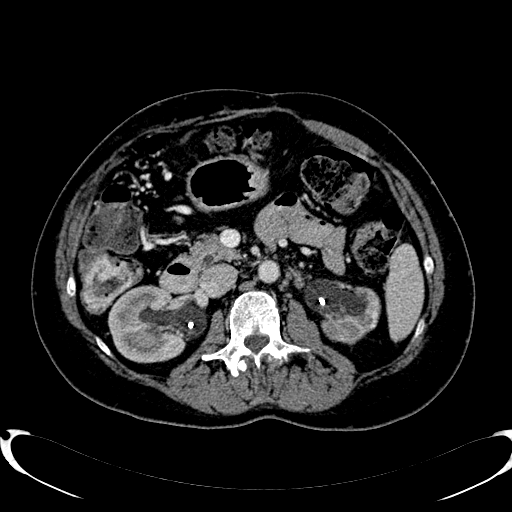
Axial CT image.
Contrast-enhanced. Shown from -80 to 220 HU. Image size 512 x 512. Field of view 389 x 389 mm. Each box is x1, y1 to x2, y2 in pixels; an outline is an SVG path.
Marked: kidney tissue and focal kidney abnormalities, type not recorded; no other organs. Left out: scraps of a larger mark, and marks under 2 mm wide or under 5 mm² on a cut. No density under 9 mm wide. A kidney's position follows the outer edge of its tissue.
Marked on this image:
The right renal parenchyma is at x1=106 y1=284 x2=187 y2=366; the slice crosses its middle third. Left kidney tissue: x1=319 y1=285 x2=383 y2=344, cut through its middle third.
No focal abnormality is marked in either kidney on this image.